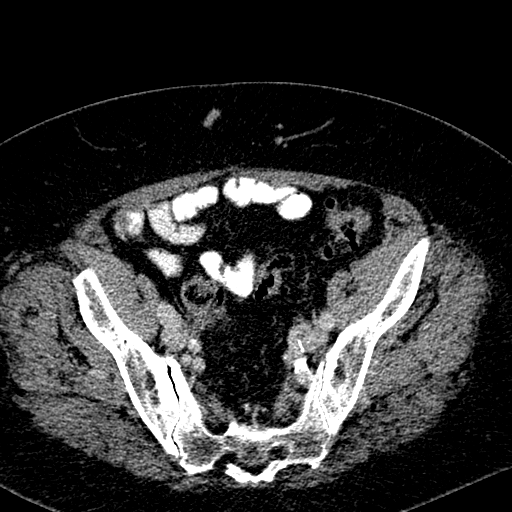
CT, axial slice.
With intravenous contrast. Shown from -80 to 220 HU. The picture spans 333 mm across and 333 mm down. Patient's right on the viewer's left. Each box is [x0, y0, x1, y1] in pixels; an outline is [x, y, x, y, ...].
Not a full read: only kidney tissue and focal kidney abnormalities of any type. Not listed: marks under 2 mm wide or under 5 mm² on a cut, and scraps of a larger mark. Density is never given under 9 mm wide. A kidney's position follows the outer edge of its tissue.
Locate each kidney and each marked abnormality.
No kidney is on this slice, which lies roughly 10 cm below the level of the kidneys.